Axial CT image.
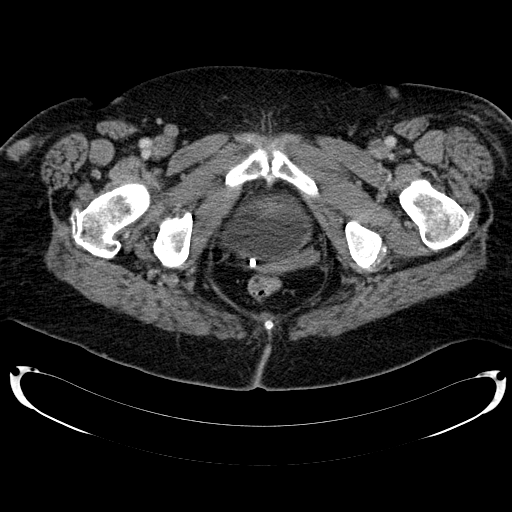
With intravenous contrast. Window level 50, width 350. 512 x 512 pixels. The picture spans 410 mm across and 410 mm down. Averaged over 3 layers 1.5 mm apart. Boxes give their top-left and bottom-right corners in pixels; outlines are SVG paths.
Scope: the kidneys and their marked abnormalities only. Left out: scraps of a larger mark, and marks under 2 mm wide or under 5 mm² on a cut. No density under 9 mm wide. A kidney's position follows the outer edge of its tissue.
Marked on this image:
No kidney is on this slice, which lies about 18 cm below the level of the kidney.